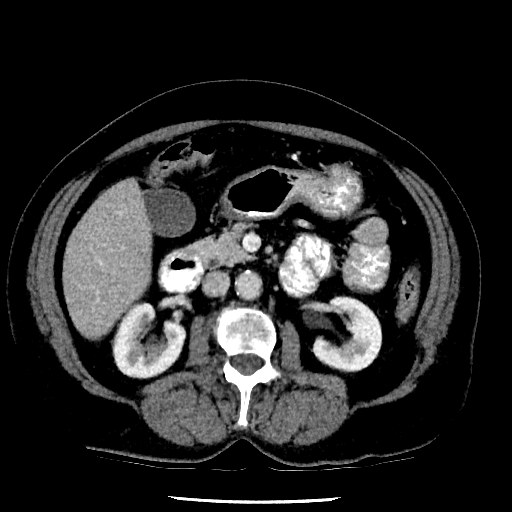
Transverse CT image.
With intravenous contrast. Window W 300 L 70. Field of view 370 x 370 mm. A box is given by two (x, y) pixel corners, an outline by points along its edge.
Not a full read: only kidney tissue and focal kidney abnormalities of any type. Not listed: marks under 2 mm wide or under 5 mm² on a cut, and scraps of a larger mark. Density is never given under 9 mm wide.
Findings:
Right kidney (113, 301)-(186, 379). Left kidney (312, 295)-(384, 373), at the level of its mid portion.
No focal abnormality is marked in either kidney on this image.